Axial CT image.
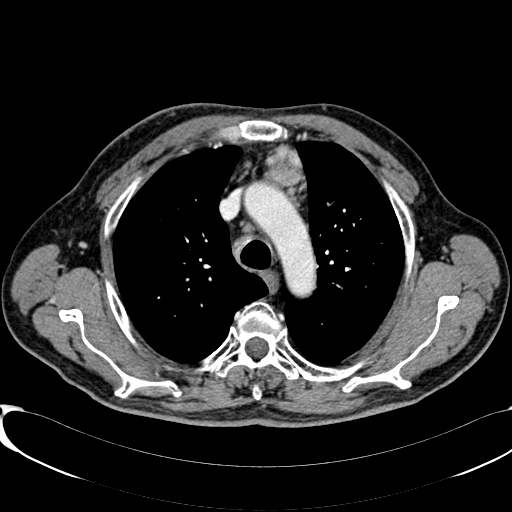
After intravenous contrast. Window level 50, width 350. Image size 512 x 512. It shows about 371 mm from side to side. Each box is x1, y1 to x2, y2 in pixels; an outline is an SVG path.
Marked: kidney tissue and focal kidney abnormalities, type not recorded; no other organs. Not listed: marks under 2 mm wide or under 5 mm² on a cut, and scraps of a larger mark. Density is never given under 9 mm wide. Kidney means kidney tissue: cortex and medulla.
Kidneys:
No kidney is on this slice, which lies about 19 cm above the level of the kidneys.